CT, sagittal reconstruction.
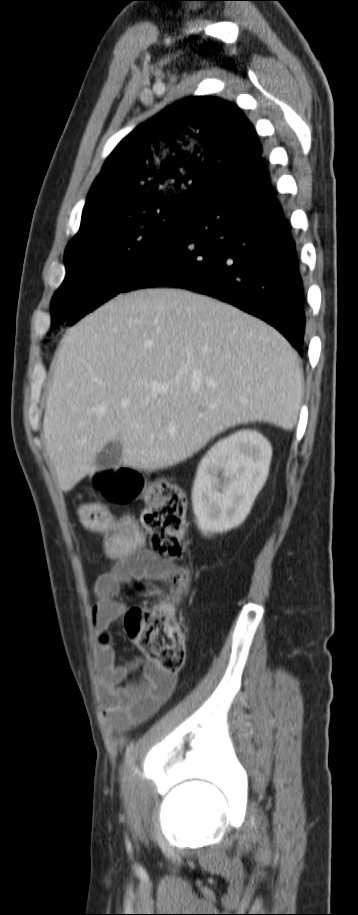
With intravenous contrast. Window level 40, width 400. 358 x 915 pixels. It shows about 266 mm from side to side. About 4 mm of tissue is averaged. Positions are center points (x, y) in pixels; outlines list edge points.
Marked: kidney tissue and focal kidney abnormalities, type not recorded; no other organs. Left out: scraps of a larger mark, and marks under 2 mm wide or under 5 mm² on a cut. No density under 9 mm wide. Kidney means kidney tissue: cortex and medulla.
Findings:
Right kidney tissue: outline (240, 430) (255, 430) (261, 433) (270, 443) (272, 456) (266, 481) (256, 496) (247, 517) (239, 526) (220, 534) (204, 534) (201, 532) (197, 525) (192, 506) (192, 490) (199, 463) (207, 451) (216, 442).
The right kidney shows no marked focal lesion here.